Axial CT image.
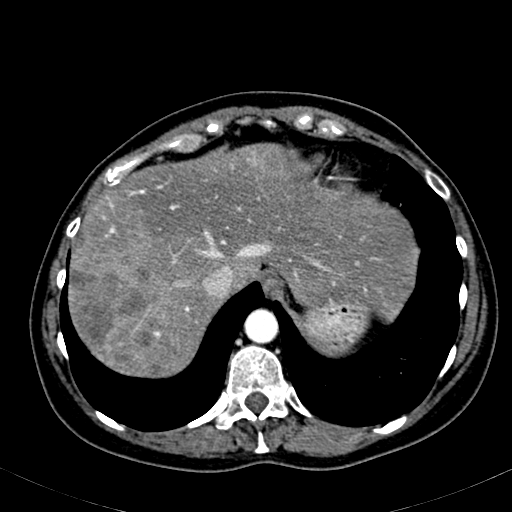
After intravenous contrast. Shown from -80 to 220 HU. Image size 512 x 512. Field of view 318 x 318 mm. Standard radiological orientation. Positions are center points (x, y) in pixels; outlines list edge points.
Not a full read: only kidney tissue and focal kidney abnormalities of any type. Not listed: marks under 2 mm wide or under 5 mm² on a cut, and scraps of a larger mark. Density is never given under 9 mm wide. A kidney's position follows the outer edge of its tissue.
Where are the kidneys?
The slice lies above the level of the kidneys, by roughly 4 cm; no kidney tissue is cut.
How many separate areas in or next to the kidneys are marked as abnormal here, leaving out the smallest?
None.